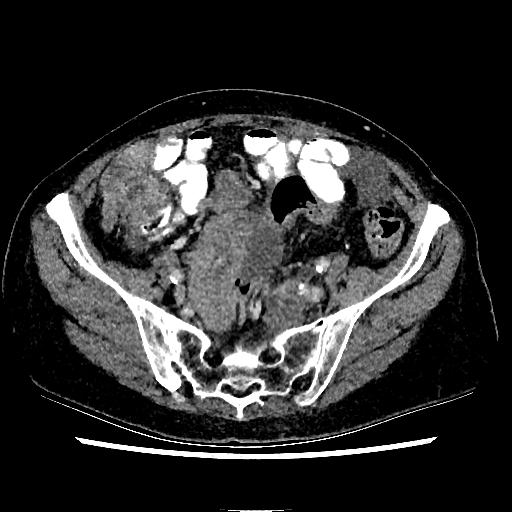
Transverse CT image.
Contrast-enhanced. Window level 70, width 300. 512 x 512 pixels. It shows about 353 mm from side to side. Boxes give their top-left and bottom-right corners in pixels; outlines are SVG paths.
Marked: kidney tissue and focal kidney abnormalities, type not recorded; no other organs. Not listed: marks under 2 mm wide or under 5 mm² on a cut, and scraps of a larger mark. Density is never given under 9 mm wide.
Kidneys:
The slice lies below the level of the kidneys, by roughly 8 cm; no kidney tissue is cut.